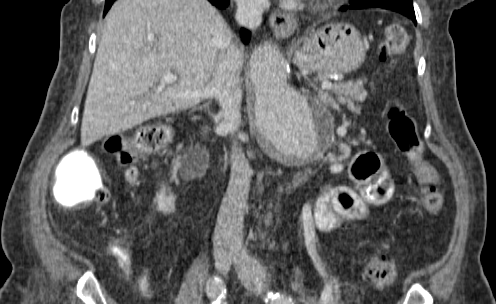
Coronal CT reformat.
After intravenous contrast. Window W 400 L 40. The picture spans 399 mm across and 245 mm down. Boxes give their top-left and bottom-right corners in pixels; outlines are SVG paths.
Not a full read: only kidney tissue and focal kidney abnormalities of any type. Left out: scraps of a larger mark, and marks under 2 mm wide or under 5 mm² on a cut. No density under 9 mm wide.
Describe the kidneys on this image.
Right kidney tissue: outline M164 188L165 189V194L167 196H173L174 198L173 208L167 213L159 211L155 205V198L158 195V192Z. The left kidney is not seen on this cut.
Focal abnormality of the right kidney, at x1=150 y1=159 x2=158 y2=171; seen only at its margin on this cut.
0.6 x 0.6 cm focal abnormality of the right kidney, at x1=164 y1=187 x2=172 y2=197.